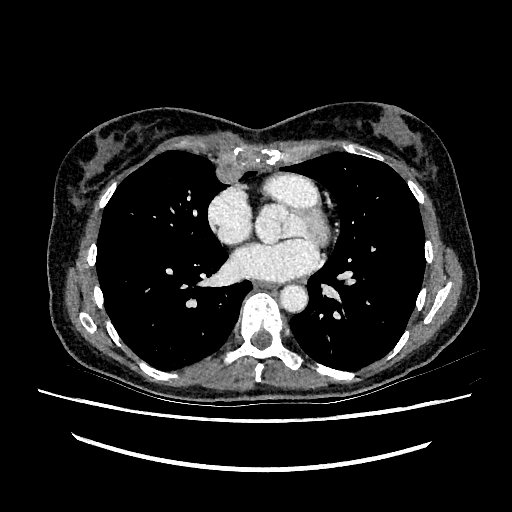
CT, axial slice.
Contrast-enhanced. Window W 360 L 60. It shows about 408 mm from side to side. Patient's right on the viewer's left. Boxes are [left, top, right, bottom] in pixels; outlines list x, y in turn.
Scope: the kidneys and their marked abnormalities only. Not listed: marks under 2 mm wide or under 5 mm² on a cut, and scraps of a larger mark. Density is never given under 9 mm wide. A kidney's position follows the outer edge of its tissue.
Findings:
No kidney is on this slice, which lies about 10 cm above the level of the kidneys.